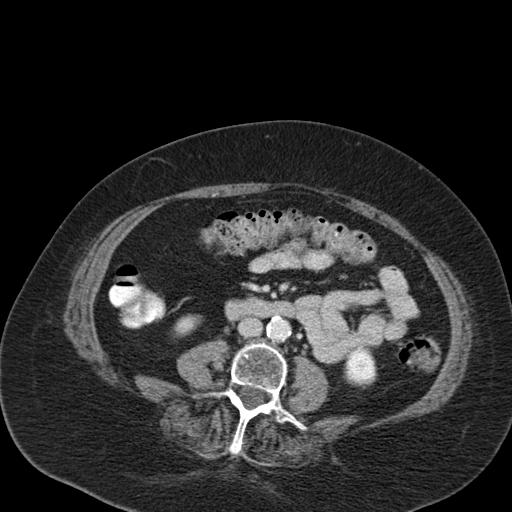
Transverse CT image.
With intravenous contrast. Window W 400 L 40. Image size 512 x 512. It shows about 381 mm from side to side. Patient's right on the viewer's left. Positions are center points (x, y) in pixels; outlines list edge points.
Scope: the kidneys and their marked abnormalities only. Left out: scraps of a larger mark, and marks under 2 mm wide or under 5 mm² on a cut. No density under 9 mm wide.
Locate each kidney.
Right kidney tissue: outline (187, 316) (198, 317) (199, 323) (196, 325) (196, 327) (194, 329) (192, 329) (191, 331) (187, 333) (177, 333) (176, 332) (176, 324) (179, 322) (181, 318), at the level of its lower third. Left kidney tissue: outline (357, 349) (366, 349) (367, 351) (370, 352) (372, 358) (374, 359) (375, 378) (370, 383) (357, 384) (353, 383) (347, 379) (348, 357) (351, 355) (352, 352) (356, 351), cut through its lower third.
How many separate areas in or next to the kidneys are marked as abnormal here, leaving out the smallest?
None.
No focal abnormality is marked in either kidney on this image.